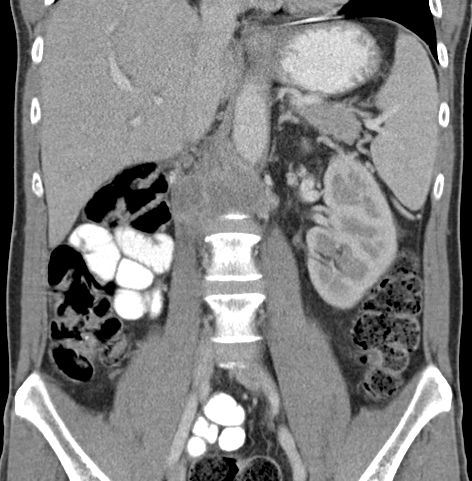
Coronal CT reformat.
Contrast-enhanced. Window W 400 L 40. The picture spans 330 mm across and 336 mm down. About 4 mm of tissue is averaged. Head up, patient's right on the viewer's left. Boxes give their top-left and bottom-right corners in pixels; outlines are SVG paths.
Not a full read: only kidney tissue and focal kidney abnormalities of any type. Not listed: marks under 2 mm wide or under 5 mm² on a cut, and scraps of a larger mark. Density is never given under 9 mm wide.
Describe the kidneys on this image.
No right kidney on this image. Left kidney tissue: x1=305 y1=152 x2=400 y2=311.
The left kidney shows no marked focal lesion here.